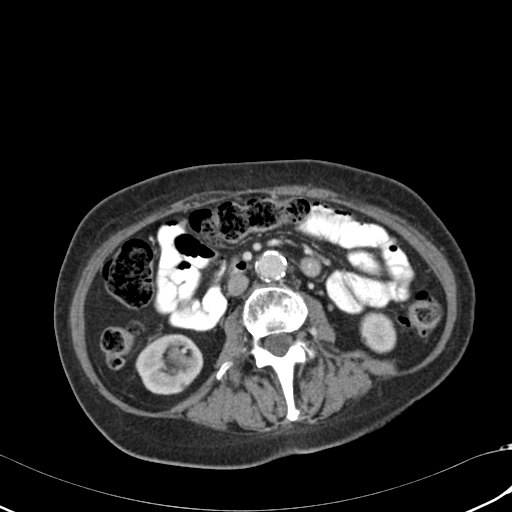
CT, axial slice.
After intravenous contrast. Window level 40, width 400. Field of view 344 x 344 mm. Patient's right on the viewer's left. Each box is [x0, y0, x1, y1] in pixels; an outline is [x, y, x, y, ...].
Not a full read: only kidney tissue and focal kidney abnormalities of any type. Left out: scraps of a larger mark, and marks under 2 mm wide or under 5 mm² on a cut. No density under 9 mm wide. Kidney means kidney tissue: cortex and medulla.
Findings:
The right renal parenchyma is at [135, 333, 205, 396]. Left kidney tissue: [358, 311, 398, 355], cut through its lower third.
Focal lesion of the right kidney, at [179, 382, 187, 389]; smaller than 5 mm in this plane.